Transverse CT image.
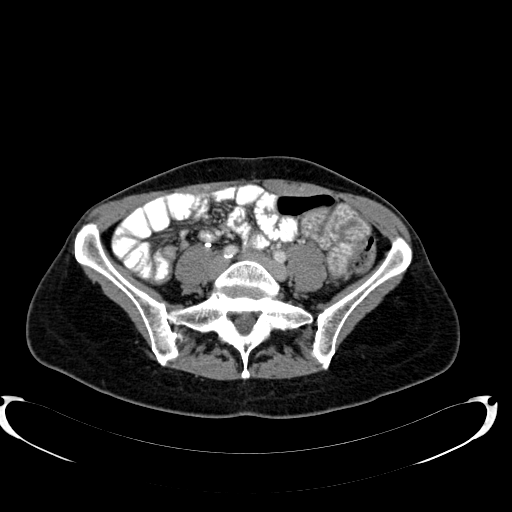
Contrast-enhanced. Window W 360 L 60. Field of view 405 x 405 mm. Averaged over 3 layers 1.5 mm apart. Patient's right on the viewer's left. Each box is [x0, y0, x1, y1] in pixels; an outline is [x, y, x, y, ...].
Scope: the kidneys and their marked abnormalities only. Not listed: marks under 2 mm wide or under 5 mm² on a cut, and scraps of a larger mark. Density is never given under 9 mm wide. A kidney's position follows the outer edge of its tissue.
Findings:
The slice lies below the level of the kidney, by roughly 6 cm; no kidney tissue is cut.